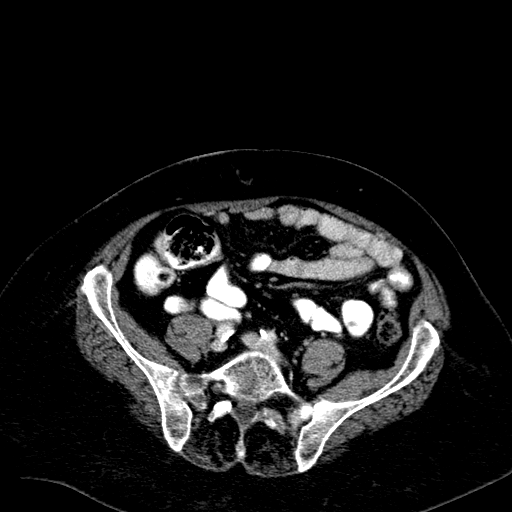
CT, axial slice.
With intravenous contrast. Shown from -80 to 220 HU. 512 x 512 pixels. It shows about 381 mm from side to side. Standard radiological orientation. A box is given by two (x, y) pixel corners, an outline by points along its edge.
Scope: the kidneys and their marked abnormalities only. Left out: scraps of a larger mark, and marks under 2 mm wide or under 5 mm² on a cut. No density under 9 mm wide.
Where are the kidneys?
The slice lies below the level of the kidneys, by roughly 6 cm; no kidney tissue is cut.
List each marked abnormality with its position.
None.